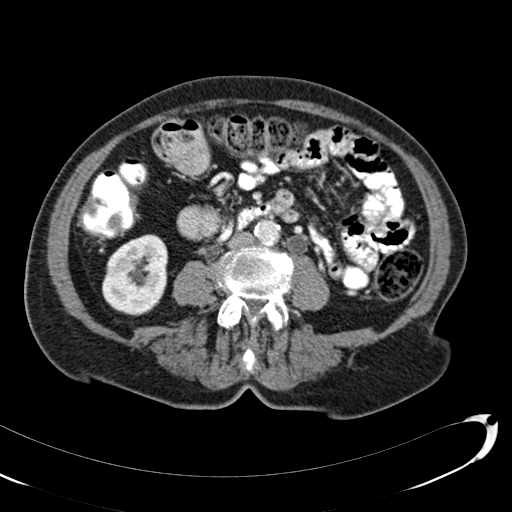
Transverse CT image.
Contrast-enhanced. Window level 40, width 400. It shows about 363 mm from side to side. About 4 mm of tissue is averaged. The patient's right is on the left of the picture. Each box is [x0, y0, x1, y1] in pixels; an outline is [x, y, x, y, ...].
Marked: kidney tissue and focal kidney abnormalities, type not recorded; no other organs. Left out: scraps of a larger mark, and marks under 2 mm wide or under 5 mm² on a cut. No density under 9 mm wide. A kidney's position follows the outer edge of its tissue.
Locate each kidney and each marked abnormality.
Right kidney tissue: [101, 233, 170, 317]. The left kidney is not seen on this cut.
The right kidney shows no marked lesion here.